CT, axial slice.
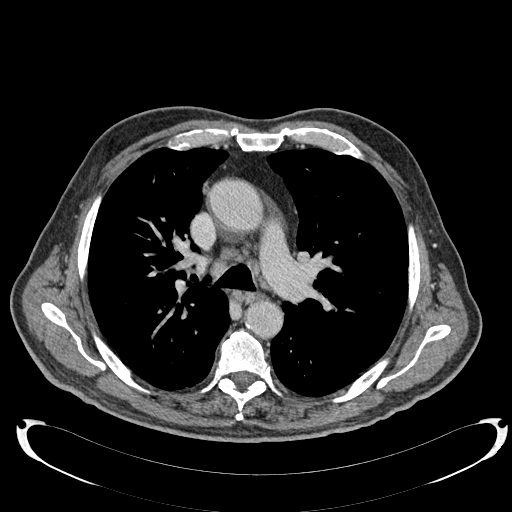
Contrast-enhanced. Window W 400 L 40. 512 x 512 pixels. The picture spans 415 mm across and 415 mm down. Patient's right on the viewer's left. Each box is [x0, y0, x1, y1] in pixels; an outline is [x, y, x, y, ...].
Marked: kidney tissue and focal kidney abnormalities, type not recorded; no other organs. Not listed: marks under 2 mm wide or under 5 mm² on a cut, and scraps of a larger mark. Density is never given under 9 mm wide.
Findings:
The slice lies above the level of the kidneys, by about 21 cm; no kidney tissue is cut.